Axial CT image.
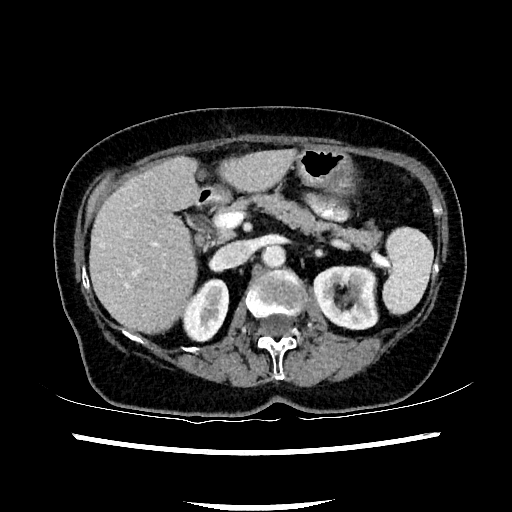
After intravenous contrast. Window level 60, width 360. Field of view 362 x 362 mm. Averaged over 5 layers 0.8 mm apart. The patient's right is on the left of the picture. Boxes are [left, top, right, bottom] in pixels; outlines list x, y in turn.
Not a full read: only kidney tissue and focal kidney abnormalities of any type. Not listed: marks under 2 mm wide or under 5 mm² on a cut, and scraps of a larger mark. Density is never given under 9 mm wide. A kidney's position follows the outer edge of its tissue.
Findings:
Right kidney [182, 277, 231, 343], cut through its upper pole. The left renal parenchyma is at [312, 265, 380, 332], cut through its upper pole.
No focal abnormality is marked in either kidney on this image.